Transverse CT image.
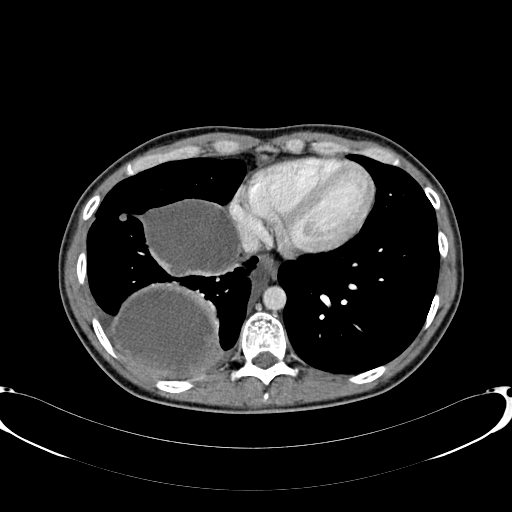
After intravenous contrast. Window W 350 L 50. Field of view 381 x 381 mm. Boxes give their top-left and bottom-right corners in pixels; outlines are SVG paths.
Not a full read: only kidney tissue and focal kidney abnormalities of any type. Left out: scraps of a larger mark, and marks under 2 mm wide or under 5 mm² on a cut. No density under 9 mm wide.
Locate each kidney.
No kidney is on this slice, which lies about 6 cm above the level of the kidneys.
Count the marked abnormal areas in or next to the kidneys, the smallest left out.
None.